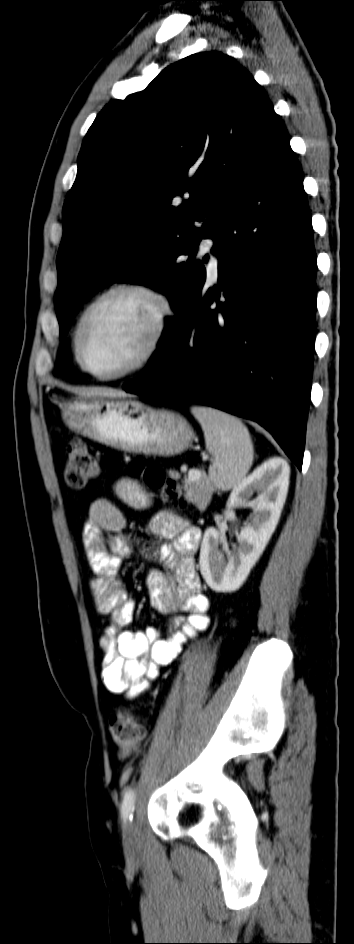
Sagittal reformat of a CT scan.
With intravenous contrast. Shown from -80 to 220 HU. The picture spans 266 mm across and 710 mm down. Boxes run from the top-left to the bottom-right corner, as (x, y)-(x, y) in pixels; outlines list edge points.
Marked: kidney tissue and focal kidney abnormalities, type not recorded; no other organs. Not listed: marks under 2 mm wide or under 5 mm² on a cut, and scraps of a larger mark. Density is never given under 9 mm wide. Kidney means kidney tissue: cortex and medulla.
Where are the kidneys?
Left kidney (197, 455)-(292, 594).
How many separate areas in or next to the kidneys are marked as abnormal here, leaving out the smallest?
None.
No focal abnormality is recorded in the left kidney on this cut.